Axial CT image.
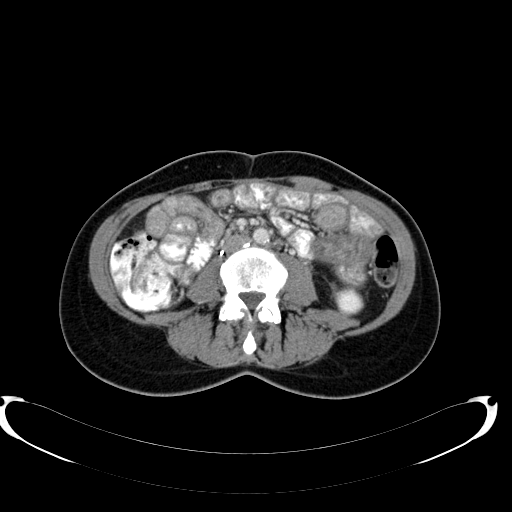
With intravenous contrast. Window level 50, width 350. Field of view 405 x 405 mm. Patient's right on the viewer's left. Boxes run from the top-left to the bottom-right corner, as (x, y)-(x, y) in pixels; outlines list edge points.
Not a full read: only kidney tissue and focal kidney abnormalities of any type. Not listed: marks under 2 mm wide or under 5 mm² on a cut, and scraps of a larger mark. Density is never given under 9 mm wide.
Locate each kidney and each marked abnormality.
The right kidney is not seen on this cut. The left renal parenchyma is at (336, 290)-(363, 315), cut through its lower pole.
No focal abnormality is marked in the left kidney on this image.